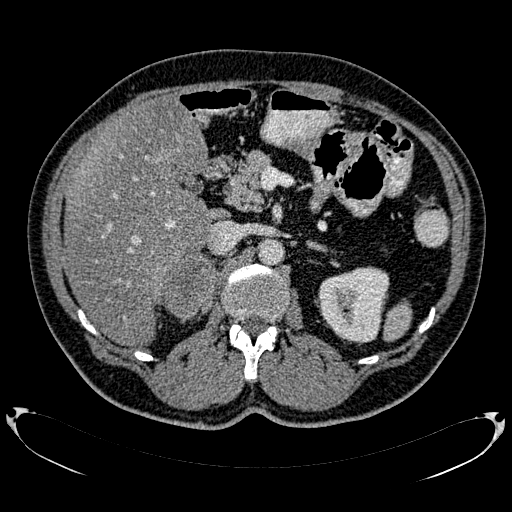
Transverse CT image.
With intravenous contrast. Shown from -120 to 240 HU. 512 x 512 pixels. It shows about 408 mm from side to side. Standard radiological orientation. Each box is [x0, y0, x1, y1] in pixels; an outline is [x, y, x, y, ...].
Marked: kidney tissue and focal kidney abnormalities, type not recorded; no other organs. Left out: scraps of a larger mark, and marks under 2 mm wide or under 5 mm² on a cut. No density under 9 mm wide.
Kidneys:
The right kidney is not seen on this cut. Left kidney tissue: [318, 266, 390, 344], at the level of its upper third.
No focal abnormality is marked in the left kidney on this image.